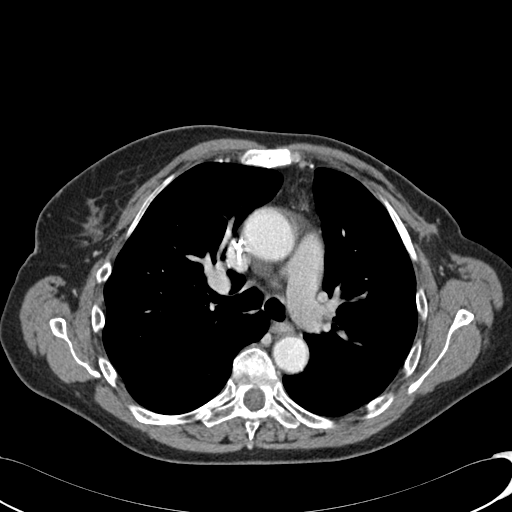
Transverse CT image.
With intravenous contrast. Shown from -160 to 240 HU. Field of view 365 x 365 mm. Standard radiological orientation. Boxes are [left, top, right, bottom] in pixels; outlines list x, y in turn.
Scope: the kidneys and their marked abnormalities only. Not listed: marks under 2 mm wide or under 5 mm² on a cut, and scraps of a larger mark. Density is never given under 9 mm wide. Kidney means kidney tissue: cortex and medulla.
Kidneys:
The slice lies above the level of the kidneys, by roughly 14 cm; no kidney tissue is cut.